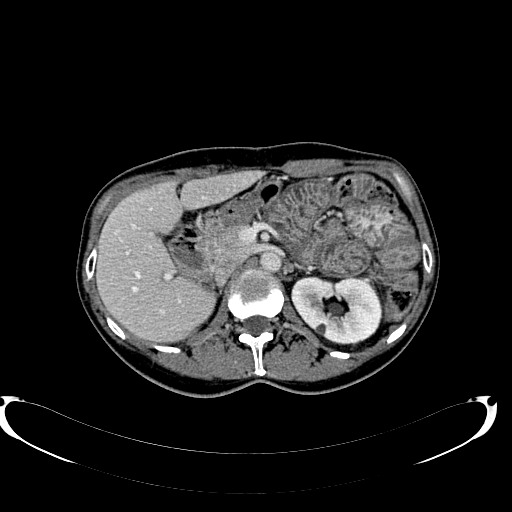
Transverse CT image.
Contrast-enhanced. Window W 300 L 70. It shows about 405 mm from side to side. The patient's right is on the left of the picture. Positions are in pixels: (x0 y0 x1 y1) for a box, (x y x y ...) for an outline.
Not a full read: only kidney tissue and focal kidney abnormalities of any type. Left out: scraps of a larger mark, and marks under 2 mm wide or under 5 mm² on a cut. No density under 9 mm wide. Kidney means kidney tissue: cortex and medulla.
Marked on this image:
The right renal fossa holds no kidney. Left kidney tissue: outline (309 277 325 280 325 282 333 283 335 286 336 283 348 279 362 281 370 286 376 293 381 307 381 318 373 334 364 340 356 343 337 343 331 341 324 336 326 326 323 323 320 324 315 329 302 318 292 301 293 287 296 285 298 281).
[{"finding": "focal lesion", "kidney": "left", "site": "posteromedial part", "size": "1.0 x 0.8 cm", "location": "(314 322 327 337)"}]